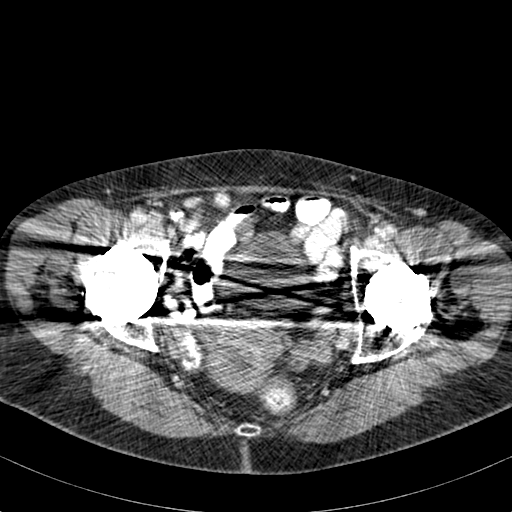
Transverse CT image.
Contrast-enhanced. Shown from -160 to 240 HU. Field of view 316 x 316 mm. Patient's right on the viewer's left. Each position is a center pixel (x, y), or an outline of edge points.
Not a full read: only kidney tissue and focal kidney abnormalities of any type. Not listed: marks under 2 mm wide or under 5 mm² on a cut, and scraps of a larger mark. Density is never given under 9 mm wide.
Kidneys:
This slice is about 16 cm below the level of the kidneys and shows no kidney.